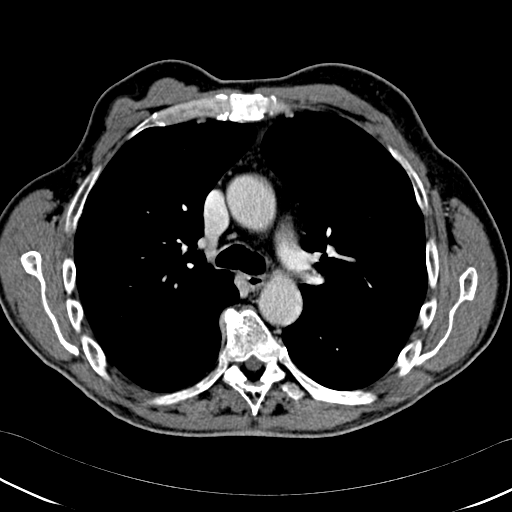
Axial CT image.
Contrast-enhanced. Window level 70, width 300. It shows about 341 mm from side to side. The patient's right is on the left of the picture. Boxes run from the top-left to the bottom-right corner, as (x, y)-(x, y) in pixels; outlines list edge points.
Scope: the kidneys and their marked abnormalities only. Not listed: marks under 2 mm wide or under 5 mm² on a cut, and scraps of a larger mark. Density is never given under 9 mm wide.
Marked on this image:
The slice lies above the level of the kidneys, by about 15 cm; no kidney tissue is cut.